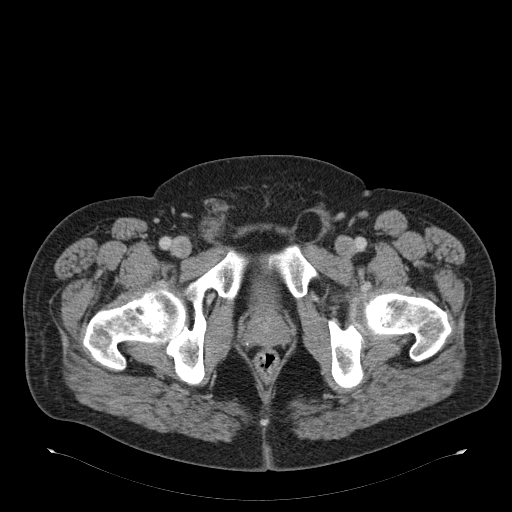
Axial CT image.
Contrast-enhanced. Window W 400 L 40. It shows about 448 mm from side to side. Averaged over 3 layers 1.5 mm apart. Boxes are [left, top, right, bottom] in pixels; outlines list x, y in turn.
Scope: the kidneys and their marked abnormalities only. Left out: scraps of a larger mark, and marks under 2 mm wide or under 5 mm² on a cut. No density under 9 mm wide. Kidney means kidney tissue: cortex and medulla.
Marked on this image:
The slice lies below the level of the kidneys, by roughly 23 cm; no kidney tissue is cut.